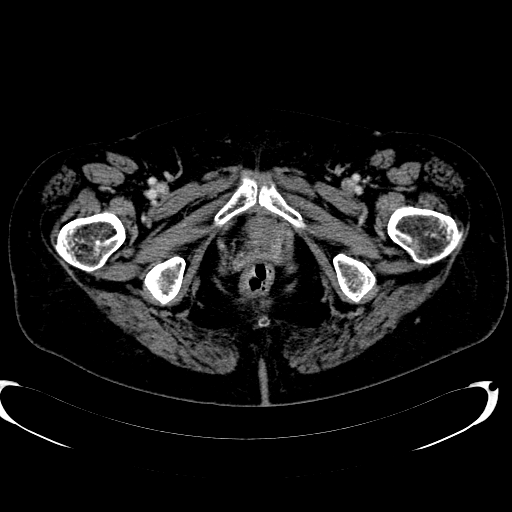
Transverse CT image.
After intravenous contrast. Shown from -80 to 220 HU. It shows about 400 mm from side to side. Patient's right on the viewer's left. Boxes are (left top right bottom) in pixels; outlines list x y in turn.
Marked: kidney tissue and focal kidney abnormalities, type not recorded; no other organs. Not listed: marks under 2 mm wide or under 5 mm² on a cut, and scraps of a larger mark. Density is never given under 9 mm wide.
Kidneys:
No kidney is on this slice, which lies roughly 17 cm below the level of the kidneys.